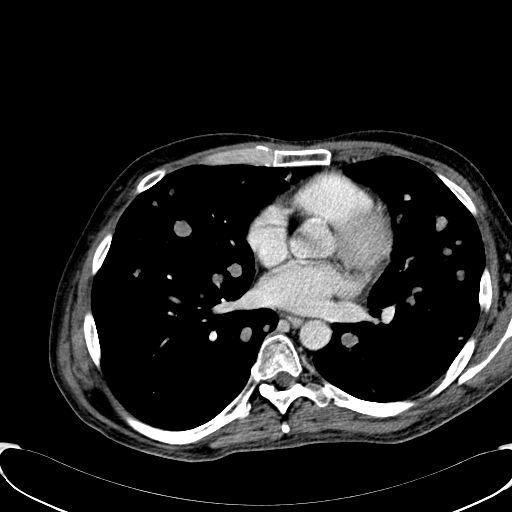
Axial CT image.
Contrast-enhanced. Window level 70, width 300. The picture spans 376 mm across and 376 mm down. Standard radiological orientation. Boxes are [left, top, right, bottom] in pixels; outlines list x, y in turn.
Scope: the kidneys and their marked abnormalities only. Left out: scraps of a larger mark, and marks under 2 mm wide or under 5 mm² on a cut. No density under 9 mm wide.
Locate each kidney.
The slice lies above the level of the kidneys, by about 13 cm; no kidney tissue is cut.
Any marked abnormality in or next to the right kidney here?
No.
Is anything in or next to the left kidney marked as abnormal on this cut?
No.